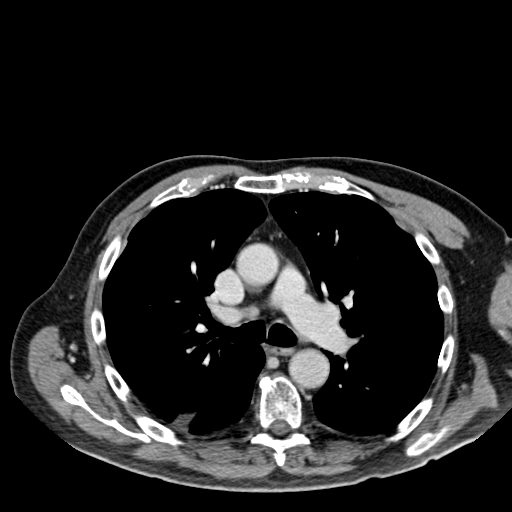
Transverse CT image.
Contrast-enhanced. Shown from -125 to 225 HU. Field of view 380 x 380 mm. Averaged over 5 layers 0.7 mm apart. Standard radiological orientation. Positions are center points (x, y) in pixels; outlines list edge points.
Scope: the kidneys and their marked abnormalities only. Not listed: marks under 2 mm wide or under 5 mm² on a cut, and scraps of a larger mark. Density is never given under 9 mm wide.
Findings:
The slice lies above the level of the kidney, by roughly 17 cm; no kidney tissue is cut.